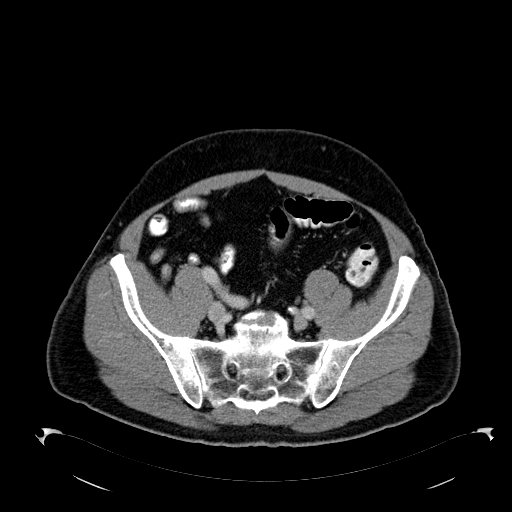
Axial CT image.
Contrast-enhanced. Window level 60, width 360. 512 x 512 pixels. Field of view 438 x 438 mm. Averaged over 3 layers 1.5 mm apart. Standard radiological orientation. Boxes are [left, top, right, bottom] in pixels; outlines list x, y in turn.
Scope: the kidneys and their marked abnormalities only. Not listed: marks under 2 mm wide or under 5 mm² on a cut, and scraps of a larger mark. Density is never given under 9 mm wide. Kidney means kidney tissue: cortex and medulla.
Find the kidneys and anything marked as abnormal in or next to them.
No kidney is on this slice, which lies roughly 8 cm below the level of the kidneys.